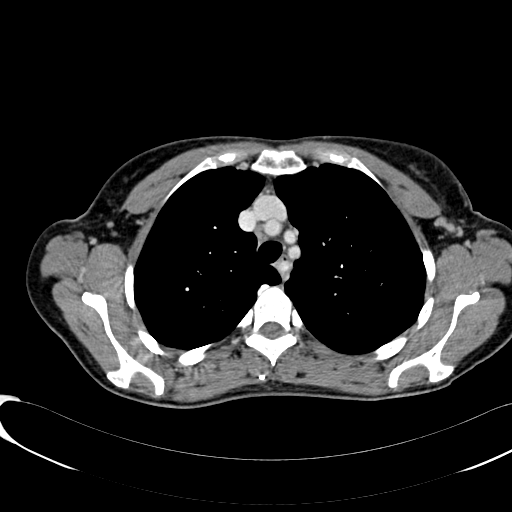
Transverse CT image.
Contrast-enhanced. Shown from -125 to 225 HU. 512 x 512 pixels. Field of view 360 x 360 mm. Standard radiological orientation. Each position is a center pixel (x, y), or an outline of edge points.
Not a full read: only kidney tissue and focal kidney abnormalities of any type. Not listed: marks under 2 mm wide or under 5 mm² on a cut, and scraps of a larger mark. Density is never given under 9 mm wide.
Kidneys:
The slice lies above the level of the kidneys, by about 19 cm; no kidney tissue is cut.